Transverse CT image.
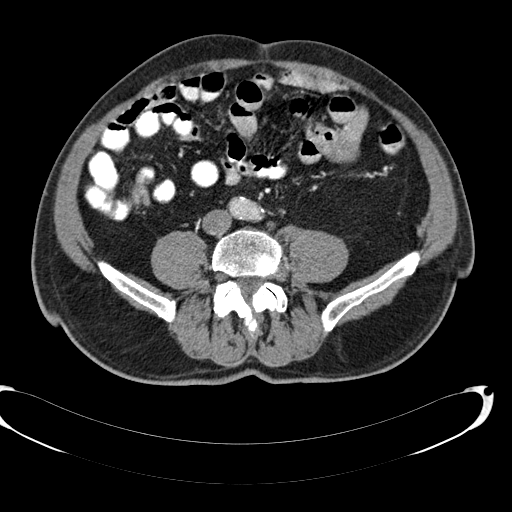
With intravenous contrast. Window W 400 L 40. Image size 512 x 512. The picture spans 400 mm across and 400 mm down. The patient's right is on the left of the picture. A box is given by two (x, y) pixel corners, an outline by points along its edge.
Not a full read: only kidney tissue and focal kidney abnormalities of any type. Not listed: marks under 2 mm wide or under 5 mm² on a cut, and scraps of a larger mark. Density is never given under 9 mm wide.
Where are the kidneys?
No kidney is on this slice, which lies roughly 3 cm below the level of the kidney.
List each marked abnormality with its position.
None.